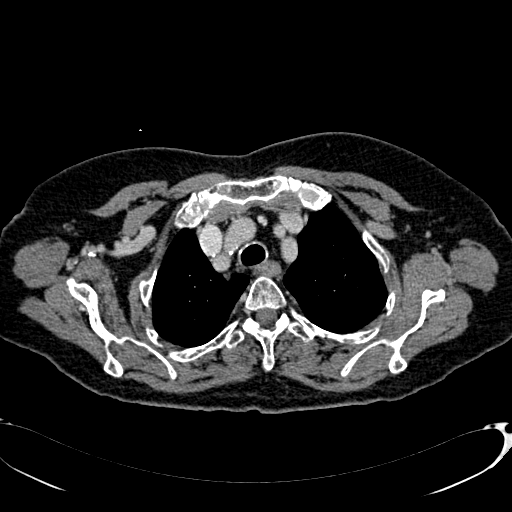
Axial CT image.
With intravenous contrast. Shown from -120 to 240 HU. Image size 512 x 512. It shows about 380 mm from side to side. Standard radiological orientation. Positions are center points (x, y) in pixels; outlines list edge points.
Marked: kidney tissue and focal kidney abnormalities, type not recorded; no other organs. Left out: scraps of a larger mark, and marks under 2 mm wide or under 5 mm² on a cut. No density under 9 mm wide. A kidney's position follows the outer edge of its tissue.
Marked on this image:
No kidney is on this slice, which lies roughly 23 cm above the level of the kidneys.